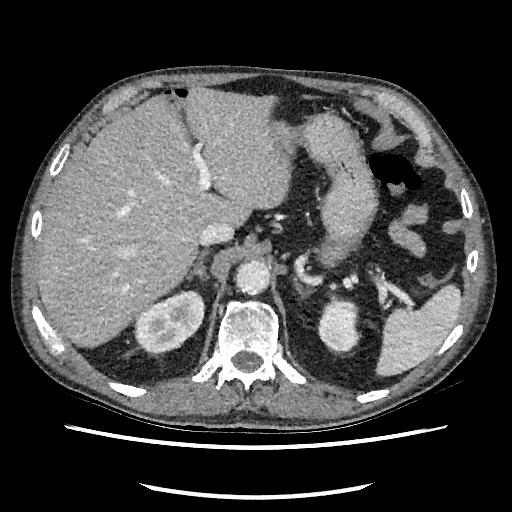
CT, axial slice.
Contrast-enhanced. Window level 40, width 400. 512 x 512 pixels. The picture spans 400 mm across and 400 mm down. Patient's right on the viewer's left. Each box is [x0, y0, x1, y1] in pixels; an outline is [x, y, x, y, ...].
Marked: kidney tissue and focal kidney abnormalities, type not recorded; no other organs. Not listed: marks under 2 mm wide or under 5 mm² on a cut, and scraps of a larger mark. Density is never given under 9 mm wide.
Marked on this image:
Right kidney tissue: [134, 290, 206, 355], at the level of its upper pole. Left kidney tissue: [317, 299, 362, 354], cut through its upper pole.
No focal abnormality is recorded in either kidney on this cut.